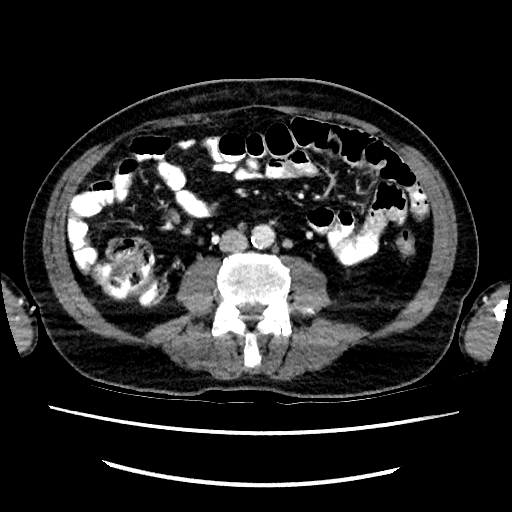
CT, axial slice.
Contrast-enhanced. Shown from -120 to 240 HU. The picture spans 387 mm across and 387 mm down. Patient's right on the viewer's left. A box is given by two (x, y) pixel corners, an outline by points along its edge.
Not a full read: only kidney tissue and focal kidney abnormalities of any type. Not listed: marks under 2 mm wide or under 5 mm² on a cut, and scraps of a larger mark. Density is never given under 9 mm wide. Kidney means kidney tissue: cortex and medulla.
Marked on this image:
The slice lies below the level of the kidney, by less than 3 cm; no kidney tissue is cut.